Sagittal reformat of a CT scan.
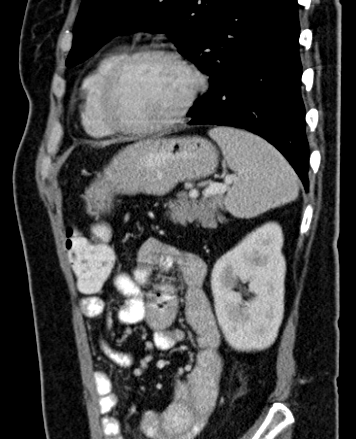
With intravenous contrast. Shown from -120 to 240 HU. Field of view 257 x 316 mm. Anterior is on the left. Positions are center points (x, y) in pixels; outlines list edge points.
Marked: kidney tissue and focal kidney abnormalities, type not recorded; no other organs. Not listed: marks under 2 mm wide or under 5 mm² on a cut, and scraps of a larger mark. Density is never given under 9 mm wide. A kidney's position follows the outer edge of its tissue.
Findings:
Left kidney tissue: outline (268, 222) (277, 223) (281, 227) (284, 238) (283, 254) (286, 261) (285, 293) (283, 299) (284, 313) (276, 340) (270, 347) (260, 351) (240, 351) (226, 342) (217, 322) (214, 300) (210, 285) (211, 274) (214, 265) (219, 258) (235, 247) (252, 231).